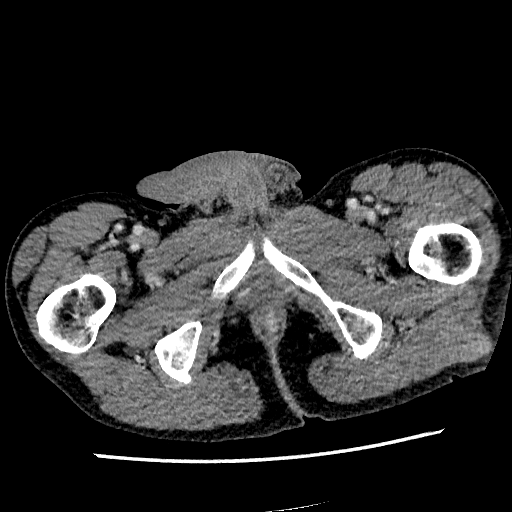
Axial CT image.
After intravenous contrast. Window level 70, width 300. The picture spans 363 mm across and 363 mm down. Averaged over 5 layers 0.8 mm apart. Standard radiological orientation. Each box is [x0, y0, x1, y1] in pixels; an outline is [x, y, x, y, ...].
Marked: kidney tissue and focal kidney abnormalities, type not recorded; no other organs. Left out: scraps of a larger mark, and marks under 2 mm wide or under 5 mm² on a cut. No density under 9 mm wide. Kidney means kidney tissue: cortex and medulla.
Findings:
No kidney is on this slice, which lies about 20 cm below the level of the kidneys.